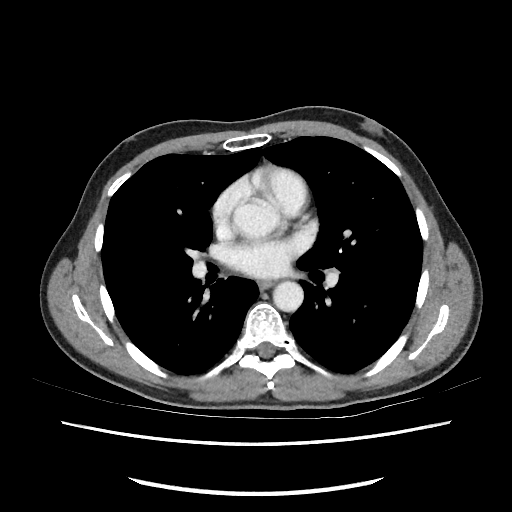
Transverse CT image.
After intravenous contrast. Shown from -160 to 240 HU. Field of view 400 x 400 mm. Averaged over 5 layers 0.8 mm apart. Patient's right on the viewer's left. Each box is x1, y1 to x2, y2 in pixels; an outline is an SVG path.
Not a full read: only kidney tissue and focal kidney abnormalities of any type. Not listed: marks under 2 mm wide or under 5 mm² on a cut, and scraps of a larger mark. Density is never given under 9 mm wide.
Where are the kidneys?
No kidney is on this slice, which lies about 15 cm above the level of the kidneys.
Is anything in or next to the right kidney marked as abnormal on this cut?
No.
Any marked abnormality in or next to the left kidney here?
No.